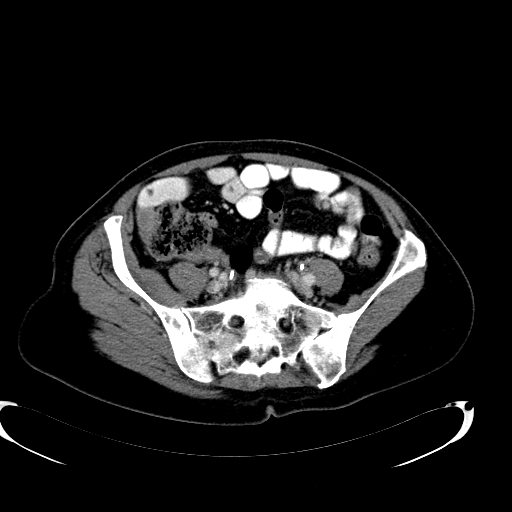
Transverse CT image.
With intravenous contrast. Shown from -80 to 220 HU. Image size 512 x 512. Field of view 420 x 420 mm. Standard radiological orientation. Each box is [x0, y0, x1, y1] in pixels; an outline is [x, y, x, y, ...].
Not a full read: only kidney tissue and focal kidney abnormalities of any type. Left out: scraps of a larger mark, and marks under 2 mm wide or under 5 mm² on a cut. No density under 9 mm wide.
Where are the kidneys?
No kidney is on this slice, which lies roughly 9 cm below the level of the kidneys.
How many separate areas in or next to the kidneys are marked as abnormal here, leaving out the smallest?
None.